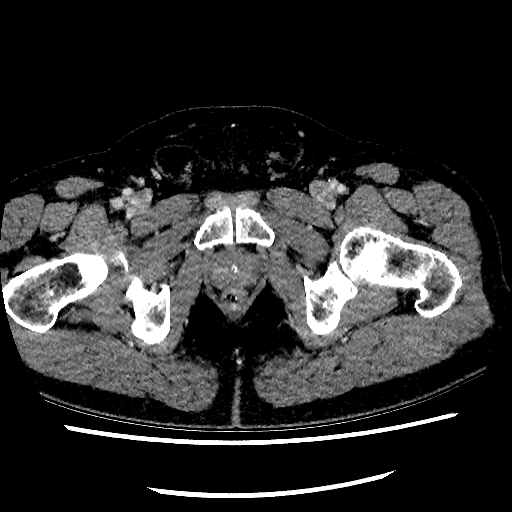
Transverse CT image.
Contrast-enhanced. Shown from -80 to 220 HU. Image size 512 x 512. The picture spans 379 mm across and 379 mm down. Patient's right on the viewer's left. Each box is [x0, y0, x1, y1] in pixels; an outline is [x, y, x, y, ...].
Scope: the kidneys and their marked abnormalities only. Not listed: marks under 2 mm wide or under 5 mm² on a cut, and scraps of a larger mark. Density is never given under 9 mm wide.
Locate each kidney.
No kidney is on this slice, which lies about 21 cm below the level of the kidneys.
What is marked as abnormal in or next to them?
None.